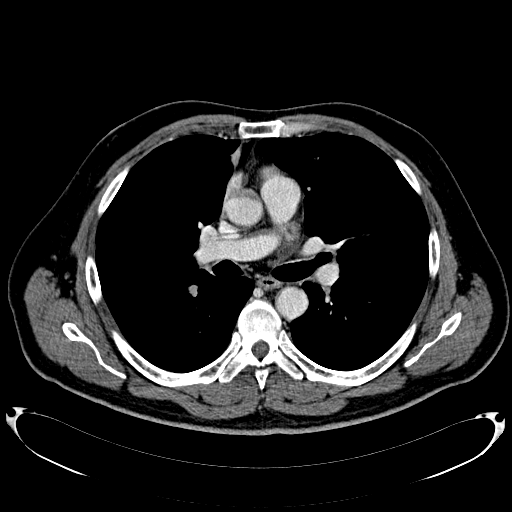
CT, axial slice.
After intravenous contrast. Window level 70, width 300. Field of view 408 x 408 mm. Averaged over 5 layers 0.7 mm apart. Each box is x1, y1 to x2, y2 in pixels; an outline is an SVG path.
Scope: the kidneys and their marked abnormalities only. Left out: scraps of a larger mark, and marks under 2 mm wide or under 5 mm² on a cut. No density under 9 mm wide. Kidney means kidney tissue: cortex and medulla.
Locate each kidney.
This slice is roughly 18 cm above the level of the kidneys and shows no kidney.
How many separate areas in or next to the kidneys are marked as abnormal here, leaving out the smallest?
None.